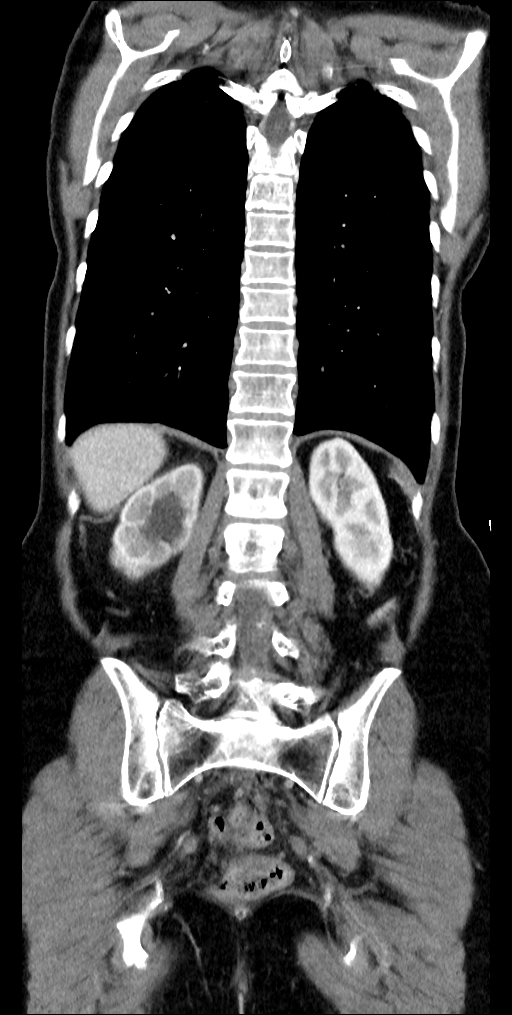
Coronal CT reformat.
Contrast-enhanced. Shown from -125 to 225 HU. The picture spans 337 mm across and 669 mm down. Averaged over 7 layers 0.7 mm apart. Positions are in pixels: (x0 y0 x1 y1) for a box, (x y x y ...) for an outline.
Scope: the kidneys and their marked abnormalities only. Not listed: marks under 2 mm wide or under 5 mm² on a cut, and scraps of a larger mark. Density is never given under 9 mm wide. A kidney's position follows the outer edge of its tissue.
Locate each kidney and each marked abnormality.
Right kidney tissue: (109 461 206 581). Left kidney tissue: (307 436 395 590).
No focal abnormality is recorded in either kidney on this cut.